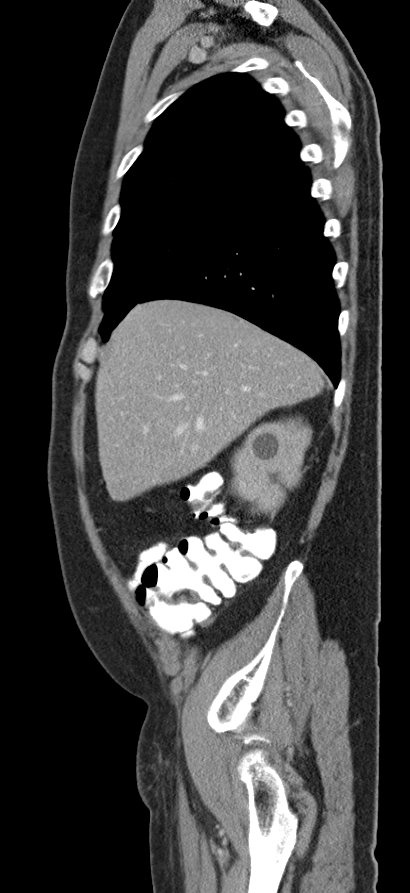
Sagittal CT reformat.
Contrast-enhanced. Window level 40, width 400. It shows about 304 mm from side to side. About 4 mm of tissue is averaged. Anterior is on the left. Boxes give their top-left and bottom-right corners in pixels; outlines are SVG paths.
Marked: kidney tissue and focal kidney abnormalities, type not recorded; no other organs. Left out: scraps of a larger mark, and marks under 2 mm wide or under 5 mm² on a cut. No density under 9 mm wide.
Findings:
Right kidney tissue: outline M293 417L302 419L310 431V438L306 450V459L301 470V482L297 485L290 487L286 491L285 499L275 511L258 513L257 507L254 503L248 499H244L239 496L235 481L233 460L252 430L270 423L288 422Z.
20 x 19 mm focal lesion of the right kidney, anterior part, at x1=252 y1=432 x2=280 y2=461; average density 5 HU, close to water in density.